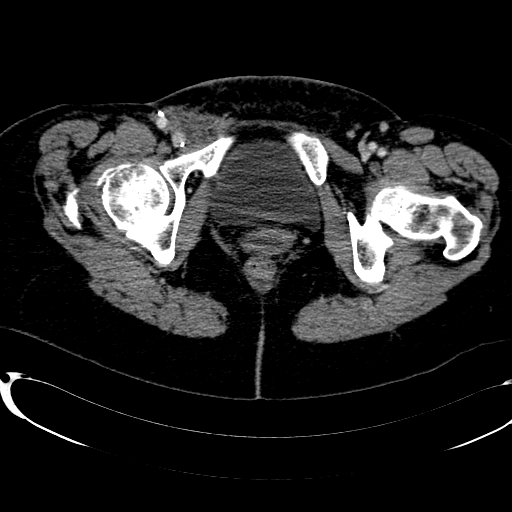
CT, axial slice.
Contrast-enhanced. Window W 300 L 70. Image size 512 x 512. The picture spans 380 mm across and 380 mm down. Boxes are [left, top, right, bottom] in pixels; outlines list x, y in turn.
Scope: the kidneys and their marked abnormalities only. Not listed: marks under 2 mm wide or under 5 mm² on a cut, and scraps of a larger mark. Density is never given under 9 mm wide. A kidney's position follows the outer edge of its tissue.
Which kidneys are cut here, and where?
This slice is about 15 cm below the level of the kidneys and shows no kidney.
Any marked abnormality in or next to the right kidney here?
No.
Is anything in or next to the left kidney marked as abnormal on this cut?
No.